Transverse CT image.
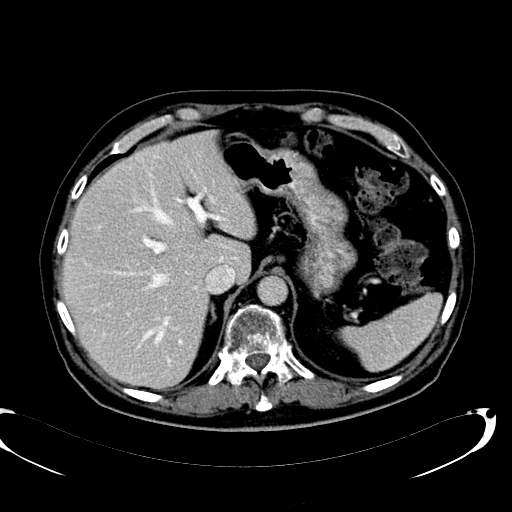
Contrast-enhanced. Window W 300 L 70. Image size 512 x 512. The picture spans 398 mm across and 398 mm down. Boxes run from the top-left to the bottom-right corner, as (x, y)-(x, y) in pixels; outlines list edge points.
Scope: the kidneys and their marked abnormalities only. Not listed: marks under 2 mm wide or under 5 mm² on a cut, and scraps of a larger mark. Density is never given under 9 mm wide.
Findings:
No kidney is on this slice, which lies about 3 cm above the level of the kidneys.